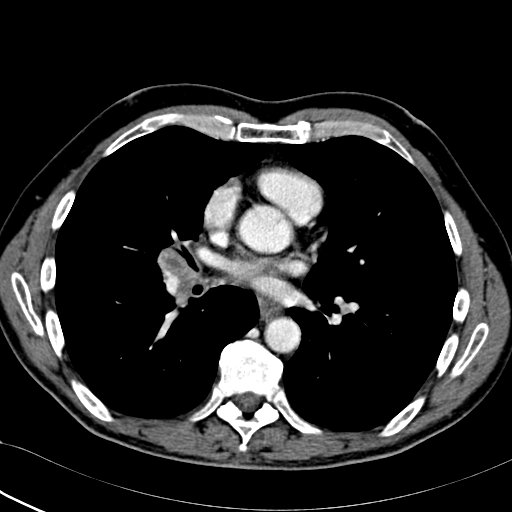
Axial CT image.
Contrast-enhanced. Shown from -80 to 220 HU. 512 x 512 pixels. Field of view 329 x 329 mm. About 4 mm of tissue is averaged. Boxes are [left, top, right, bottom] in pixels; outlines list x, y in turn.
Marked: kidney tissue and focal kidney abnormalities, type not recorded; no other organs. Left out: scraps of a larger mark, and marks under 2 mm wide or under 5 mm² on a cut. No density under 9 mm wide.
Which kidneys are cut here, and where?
The slice lies above the level of the kidney, by roughly 12 cm; no kidney tissue is cut.
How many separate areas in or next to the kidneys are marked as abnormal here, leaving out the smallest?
None.